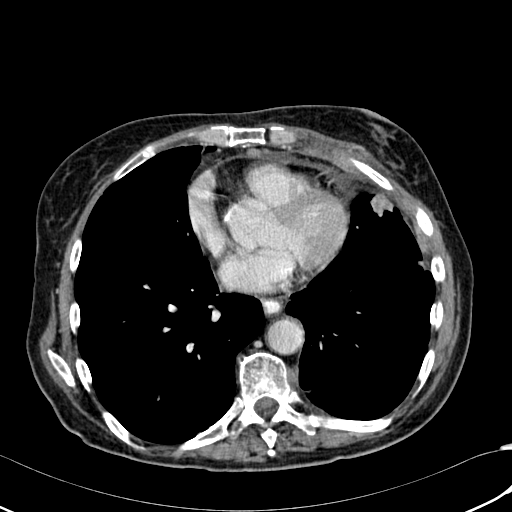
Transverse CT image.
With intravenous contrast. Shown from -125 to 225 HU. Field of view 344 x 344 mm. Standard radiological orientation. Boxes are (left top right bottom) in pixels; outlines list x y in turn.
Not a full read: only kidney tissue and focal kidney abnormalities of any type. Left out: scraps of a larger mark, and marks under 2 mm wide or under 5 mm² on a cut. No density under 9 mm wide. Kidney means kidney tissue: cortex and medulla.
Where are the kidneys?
The slice lies above the level of the kidneys, by roughly 9 cm; no kidney tissue is cut.
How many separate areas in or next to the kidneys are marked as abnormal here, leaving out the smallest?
None.